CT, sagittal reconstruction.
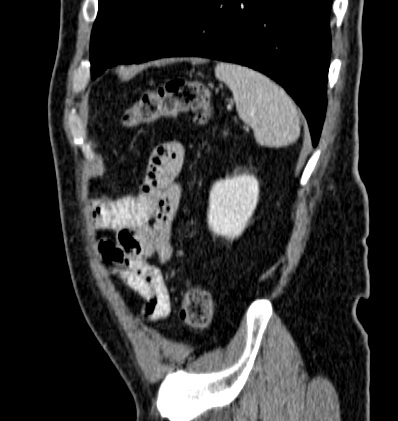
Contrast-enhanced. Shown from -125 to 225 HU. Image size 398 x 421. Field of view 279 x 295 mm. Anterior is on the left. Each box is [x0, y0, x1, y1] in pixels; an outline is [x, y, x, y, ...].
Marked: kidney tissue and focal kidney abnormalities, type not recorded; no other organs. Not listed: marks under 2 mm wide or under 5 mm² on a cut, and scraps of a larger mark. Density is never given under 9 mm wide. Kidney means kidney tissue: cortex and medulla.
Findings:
Left kidney [205, 169, 262, 242].
No focal abnormality is marked in the left kidney on this image.